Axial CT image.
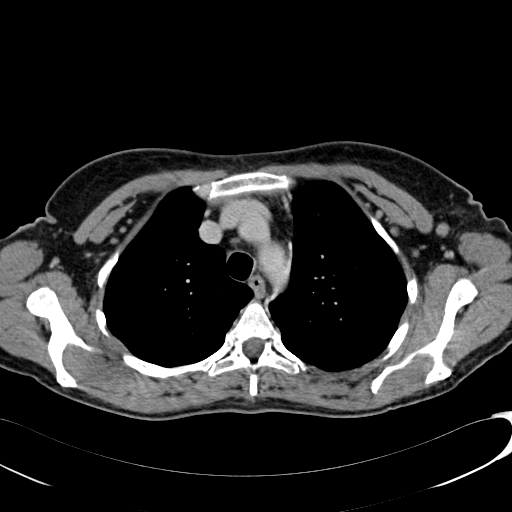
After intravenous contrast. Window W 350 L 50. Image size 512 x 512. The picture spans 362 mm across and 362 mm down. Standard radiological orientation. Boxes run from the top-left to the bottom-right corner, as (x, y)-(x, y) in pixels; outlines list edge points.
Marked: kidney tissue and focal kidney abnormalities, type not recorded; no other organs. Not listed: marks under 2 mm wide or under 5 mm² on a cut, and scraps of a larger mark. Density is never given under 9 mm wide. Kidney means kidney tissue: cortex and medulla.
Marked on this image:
This slice is roughly 17 cm above the level of the kidneys and shows no kidney.